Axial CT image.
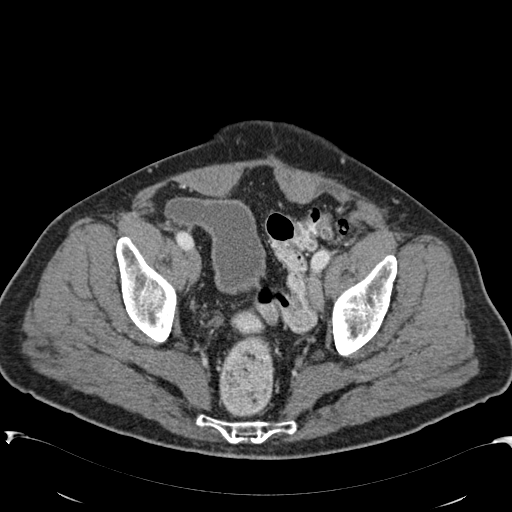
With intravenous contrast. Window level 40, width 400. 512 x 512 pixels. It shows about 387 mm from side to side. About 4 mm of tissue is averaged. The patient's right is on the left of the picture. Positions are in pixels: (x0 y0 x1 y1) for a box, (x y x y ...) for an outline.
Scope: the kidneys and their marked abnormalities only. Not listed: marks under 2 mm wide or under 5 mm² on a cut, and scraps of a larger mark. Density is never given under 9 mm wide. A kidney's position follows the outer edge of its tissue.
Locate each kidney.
No kidney is on this slice, which lies roughly 14 cm below the level of the kidneys.
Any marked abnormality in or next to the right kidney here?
No.
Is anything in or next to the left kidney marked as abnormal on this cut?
No.